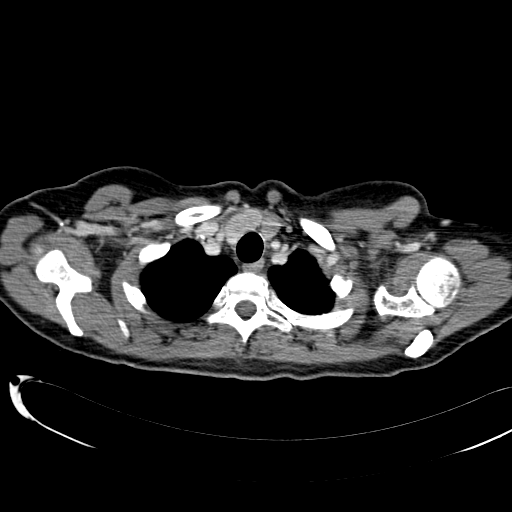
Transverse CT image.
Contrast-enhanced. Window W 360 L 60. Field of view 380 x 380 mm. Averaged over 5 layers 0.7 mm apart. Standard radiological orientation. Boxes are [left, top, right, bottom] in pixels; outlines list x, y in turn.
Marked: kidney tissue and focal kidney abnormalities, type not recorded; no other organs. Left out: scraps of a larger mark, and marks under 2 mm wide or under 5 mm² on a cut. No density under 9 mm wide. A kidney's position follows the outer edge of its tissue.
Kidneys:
No kidney is on this slice, which lies roughly 24 cm above the level of the kidneys.